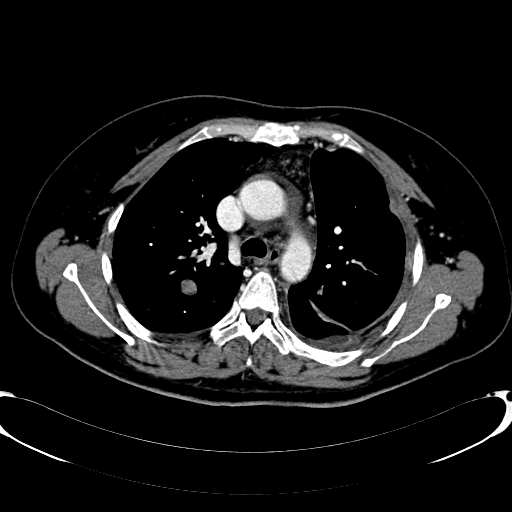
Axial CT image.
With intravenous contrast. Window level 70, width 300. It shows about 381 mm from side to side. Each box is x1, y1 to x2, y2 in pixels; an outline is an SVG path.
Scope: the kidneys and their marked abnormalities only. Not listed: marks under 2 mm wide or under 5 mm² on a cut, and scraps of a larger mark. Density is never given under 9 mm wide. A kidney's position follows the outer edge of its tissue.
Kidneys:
This slice is about 14 cm above the level of the kidneys and shows no kidney.